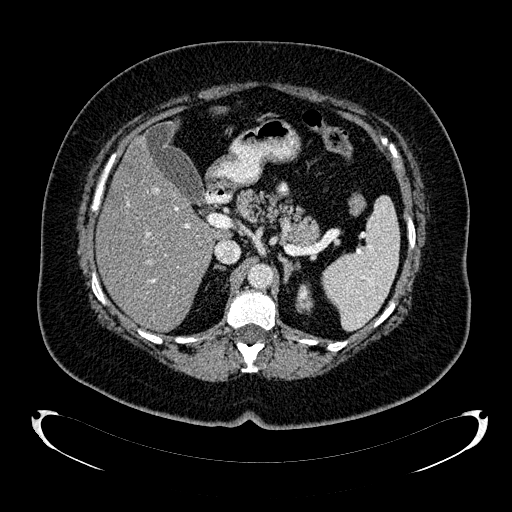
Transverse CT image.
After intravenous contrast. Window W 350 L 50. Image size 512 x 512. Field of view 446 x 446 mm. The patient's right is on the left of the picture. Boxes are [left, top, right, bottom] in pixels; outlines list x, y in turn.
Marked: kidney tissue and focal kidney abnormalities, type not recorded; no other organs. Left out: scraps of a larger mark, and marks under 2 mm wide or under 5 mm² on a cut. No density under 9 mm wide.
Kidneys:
No right kidney on this image. The left renal parenchyma is at [294, 283, 314, 314]; the slice crosses its upper pole.
The left kidney shows no marked focal abnormality here.